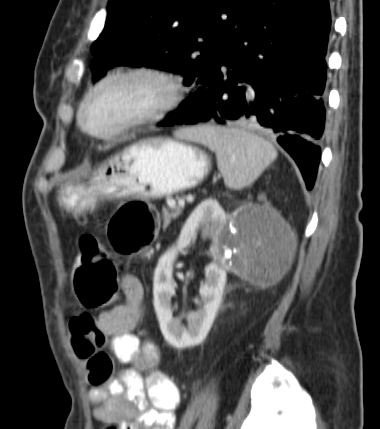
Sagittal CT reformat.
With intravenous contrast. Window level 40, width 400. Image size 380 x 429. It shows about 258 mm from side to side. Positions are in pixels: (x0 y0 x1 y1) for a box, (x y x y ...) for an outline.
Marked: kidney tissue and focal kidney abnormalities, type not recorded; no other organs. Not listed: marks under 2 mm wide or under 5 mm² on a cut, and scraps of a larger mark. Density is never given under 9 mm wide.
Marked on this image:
Left kidney tissue: outline (206 199 215 199 218 202 222 211 228 215 228 221 225 224 218 224 210 227 214 231 215 238 210 242 208 238 203 237 201 235 197 235 190 246 180 253 176 254 174 259 173 271 173 294 171 297 173 315 176 318 180 319 183 323 185 323 187 321 189 313 197 308 200 286 205 280 206 264 210 261 210 255 210 254 208 256 208 253 210 252 211 245 217 250 215 253 219 257 218 261 221 264 221 266 229 270 230 274 227 278 228 280 225 285 222 305 205 340 200 345 197 345 190 350 176 350 168 344 161 332 161 327 154 305 153 283 161 256 166 254 167 251 178 242 180 235 183 231 184 225 190 218 199 203).
- The left kidney has a focal abnormality of 6.2 x 5.5 cm, posterior part, outline (267 202 283 217 289 226 294 230 297 245 295 247 295 254 291 261 292 265 282 277 281 281 272 286 256 286 252 285 247 279 242 279 234 273 221 267 221 265 218 262 218 259 221 257 215 254 217 251 212 244 212 240 214 238 214 232 209 226 226 223 228 220 228 215 231 214 239 206 245 203 252 203 254 205 258 206); average density 45 HU, lower than the kidney tissue beside it (about 95 HU), partly over 300 HU.